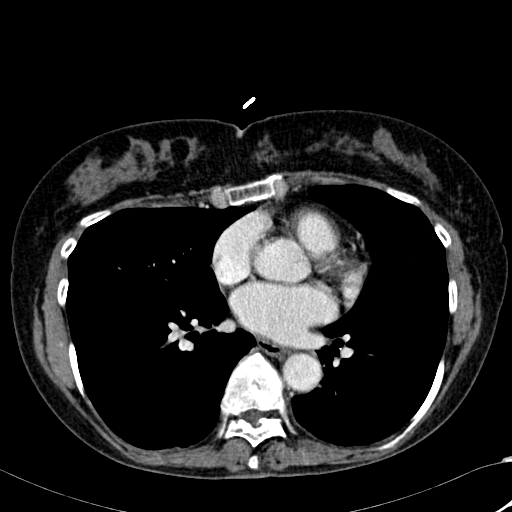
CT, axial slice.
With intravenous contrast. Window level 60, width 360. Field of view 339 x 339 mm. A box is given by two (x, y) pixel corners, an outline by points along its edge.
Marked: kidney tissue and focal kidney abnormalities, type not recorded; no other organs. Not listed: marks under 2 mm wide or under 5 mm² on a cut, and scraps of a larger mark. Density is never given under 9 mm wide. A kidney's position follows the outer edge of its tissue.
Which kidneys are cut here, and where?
This slice is about 11 cm above the level of the kidney and shows no kidney.
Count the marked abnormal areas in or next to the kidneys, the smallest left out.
None.